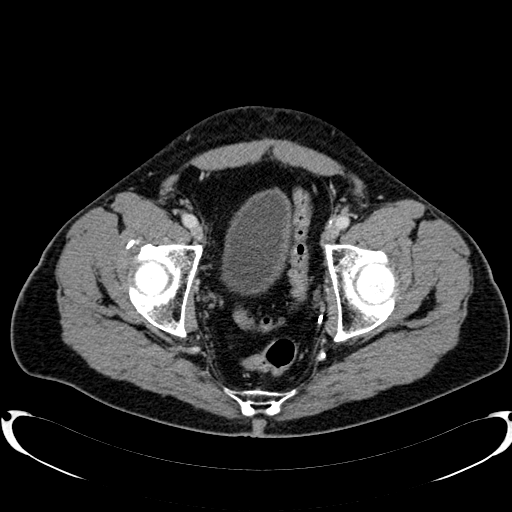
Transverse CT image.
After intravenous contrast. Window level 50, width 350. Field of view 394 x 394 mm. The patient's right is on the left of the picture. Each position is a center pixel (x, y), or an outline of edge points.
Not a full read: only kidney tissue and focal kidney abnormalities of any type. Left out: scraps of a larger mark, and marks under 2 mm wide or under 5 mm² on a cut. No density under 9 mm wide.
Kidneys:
The slice lies below the level of the kidneys, by about 15 cm; no kidney tissue is cut.